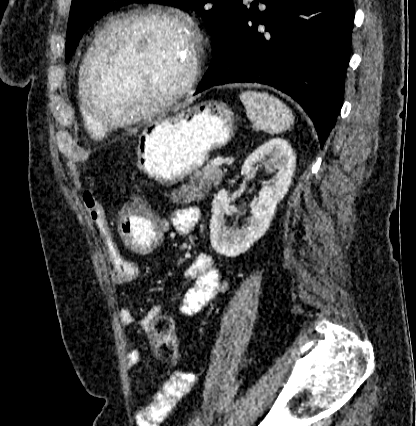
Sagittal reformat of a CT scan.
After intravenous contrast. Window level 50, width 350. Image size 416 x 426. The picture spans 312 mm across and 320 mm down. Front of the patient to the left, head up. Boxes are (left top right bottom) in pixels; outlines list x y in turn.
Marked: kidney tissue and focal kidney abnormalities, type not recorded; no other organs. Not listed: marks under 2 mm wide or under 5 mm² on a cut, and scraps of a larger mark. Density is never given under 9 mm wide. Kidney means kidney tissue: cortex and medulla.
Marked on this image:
Left kidney tissue: outline (275 138 285 139 290 143 294 150 296 161 294 165 294 177 291 181 289 188 274 212 268 229 247 251 238 256 225 255 213 247 211 242 210 221 213 209 213 200 220 192 226 191 230 196 230 213 223 218 223 220 226 224 232 226 235 229 242 229 246 224 251 213 251 206 258 200 258 194 261 187 268 181 271 177 264 171 266 163 264 161 261 161 259 165 248 174 243 174 241 172 241 168 246 158 253 150).
The left kidney shows no marked focal abnormality here.